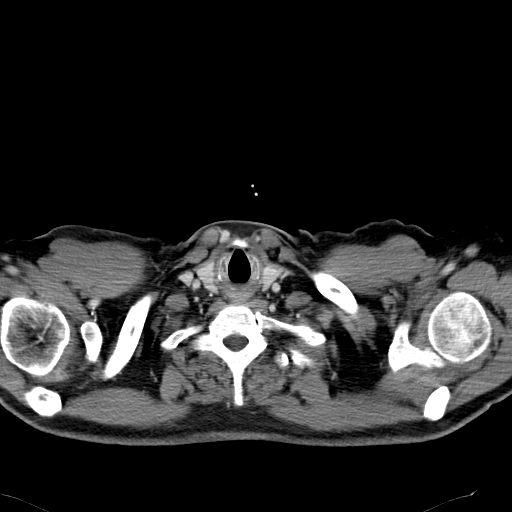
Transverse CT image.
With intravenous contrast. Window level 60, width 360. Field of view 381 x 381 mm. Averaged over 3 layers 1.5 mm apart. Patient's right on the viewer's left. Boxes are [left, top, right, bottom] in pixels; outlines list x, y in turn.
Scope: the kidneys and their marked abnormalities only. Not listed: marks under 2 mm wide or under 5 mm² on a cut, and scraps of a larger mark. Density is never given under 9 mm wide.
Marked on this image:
No kidney is on this slice, which lies roughly 27 cm above the level of the kidneys.